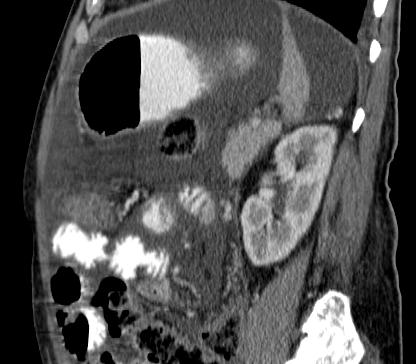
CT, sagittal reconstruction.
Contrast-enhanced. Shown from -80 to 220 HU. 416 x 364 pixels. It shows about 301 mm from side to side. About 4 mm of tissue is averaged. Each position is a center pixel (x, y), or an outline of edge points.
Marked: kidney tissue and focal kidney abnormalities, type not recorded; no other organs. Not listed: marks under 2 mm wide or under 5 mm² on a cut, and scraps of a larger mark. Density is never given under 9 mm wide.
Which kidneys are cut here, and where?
Left kidney tissue: outline (308, 126) (331, 126) (337, 134) (337, 140) (331, 157) (331, 166) (320, 200) (319, 207) (307, 232) (288, 255) (267, 266) (257, 265) (251, 260) (248, 255) (242, 238) (242, 209) (248, 198) (256, 194) (262, 195) (265, 198) (270, 199) (273, 215) (277, 221) (279, 220) (284, 212) (287, 200) (287, 196) (284, 189) (290, 181) (282, 179) (277, 174) (275, 158) (276, 147) (280, 141) (287, 135) (289, 135) (299, 128) (304, 128).
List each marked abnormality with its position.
The left kidney shows no marked focal lesion here.